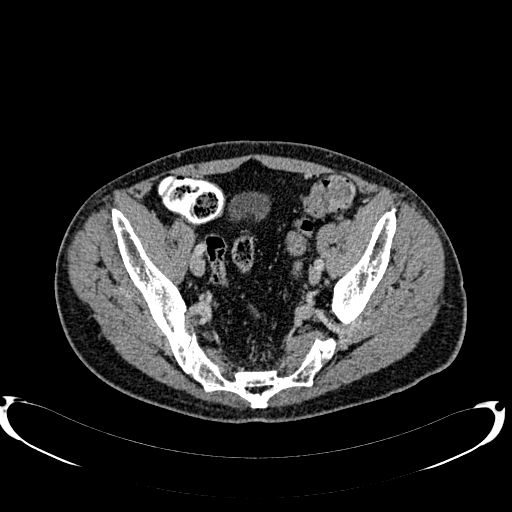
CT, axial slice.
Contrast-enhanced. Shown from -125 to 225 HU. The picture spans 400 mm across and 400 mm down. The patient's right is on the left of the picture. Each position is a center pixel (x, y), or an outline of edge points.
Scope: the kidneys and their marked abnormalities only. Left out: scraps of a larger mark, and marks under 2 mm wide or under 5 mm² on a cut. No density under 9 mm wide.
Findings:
The slice lies below the level of the kidneys, by about 11 cm; no kidney tissue is cut.